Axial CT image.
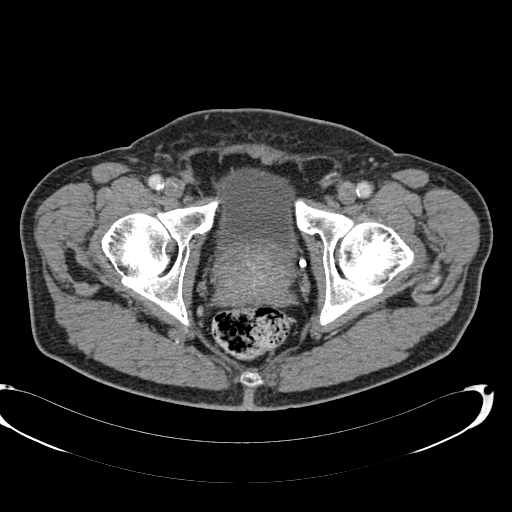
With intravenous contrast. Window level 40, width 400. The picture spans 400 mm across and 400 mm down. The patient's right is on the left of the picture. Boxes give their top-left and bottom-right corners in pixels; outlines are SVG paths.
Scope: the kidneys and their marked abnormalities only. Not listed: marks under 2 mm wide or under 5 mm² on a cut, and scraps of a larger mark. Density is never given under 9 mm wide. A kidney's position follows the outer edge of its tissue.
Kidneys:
No kidney is on this slice, which lies roughly 17 cm below the level of the kidney.